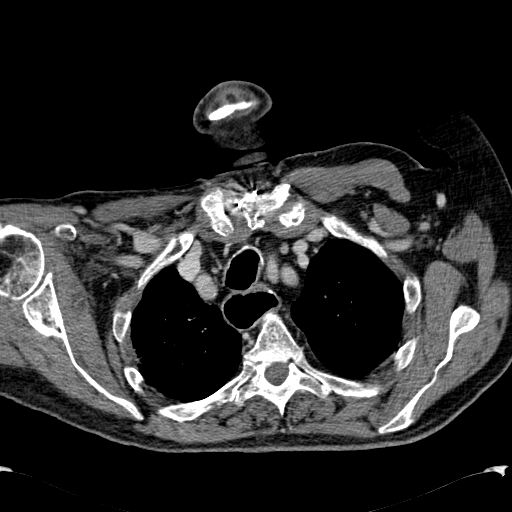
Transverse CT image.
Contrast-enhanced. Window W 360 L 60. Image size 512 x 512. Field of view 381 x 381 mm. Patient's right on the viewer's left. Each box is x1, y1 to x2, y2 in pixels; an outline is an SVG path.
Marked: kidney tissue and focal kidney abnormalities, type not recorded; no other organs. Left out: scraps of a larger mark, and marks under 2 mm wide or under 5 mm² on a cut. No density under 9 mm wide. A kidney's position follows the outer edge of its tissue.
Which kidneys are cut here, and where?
This slice is about 22 cm above the level of the kidneys and shows no kidney.
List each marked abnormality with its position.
None.